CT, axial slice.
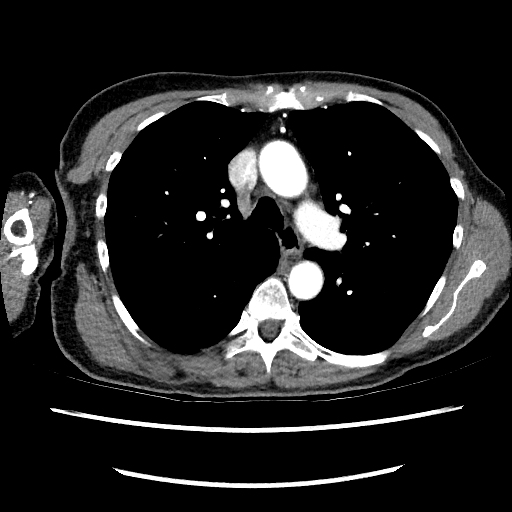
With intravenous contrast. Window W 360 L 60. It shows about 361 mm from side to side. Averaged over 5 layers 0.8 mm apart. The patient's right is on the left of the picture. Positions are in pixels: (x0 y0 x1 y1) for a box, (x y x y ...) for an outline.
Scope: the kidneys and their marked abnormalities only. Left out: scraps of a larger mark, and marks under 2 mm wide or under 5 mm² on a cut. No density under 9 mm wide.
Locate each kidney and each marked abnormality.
This slice is roughly 13 cm above the level of the kidneys and shows no kidney.